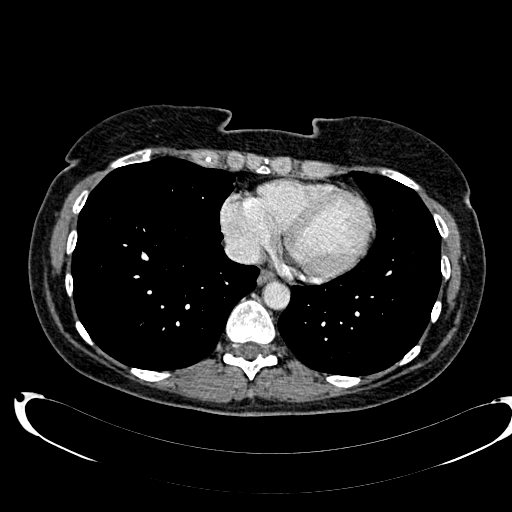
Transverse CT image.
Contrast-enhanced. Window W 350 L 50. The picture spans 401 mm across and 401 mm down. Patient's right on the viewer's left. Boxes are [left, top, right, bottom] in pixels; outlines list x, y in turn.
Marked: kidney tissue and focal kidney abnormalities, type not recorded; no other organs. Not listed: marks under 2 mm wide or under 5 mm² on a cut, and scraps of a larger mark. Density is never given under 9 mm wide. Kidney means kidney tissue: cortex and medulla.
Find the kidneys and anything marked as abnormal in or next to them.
The slice lies above the level of the kidneys, by roughly 8 cm; no kidney tissue is cut.